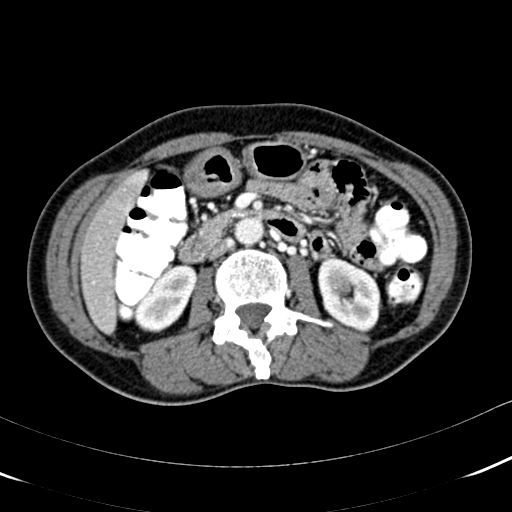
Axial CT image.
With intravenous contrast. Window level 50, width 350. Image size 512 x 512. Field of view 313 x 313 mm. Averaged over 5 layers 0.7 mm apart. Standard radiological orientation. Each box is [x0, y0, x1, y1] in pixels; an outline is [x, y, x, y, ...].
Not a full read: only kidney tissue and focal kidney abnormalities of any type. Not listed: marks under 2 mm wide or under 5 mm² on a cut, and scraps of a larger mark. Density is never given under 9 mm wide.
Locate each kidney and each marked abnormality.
Right kidney tissue: [132, 264, 198, 333]; the slice crosses its lower pole. Left kidney tissue: [317, 256, 382, 334], cut through its lower pole.
No focal lesion is recorded in either kidney on this cut.